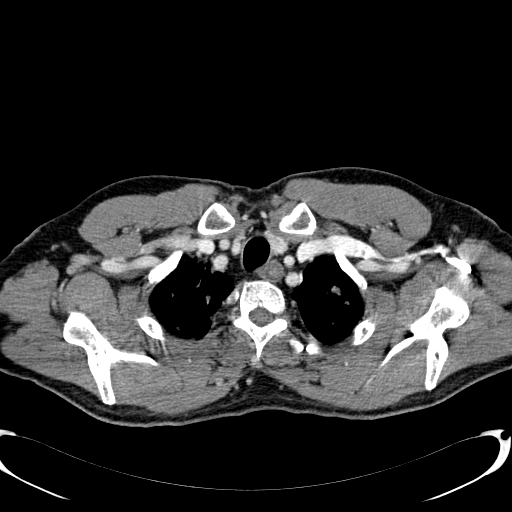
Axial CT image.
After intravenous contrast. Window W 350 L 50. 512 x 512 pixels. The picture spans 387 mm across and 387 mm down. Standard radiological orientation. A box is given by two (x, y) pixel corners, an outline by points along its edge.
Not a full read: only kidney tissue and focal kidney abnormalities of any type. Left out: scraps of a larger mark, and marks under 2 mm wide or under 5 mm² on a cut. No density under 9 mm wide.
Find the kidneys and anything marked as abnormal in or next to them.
No kidney is on this slice, which lies about 23 cm above the level of the kidney.